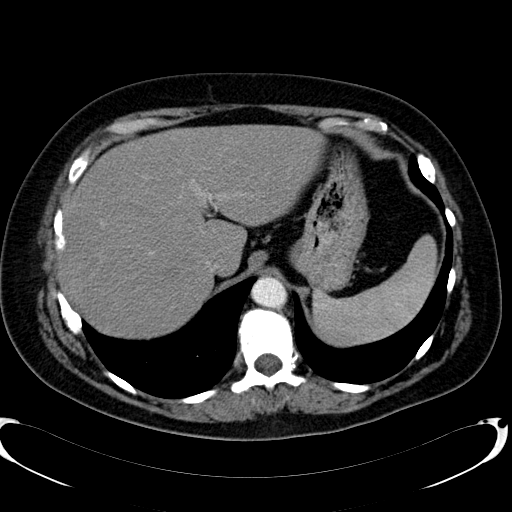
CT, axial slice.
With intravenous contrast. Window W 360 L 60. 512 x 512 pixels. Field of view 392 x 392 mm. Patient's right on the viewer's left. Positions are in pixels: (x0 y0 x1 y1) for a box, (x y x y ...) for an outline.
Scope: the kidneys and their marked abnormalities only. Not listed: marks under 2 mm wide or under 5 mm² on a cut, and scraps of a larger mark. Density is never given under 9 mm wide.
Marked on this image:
The slice lies above the level of the kidneys, by roughly 4 cm; no kidney tissue is cut.